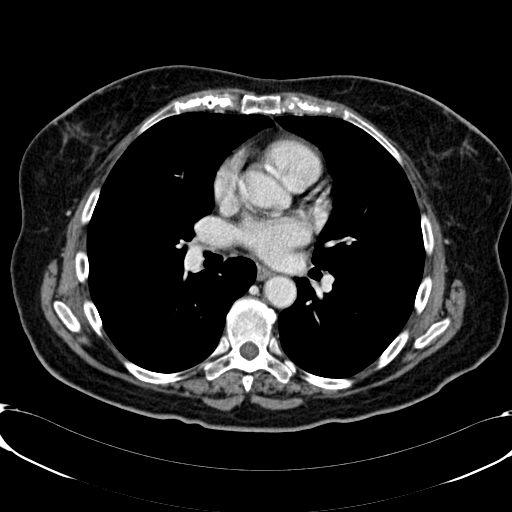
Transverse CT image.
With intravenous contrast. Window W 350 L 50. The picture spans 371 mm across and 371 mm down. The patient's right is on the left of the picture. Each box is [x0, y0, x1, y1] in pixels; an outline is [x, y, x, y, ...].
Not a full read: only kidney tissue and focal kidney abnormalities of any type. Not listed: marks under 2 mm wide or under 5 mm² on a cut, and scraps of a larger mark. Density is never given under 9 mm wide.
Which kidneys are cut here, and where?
This slice is about 10 cm above the level of the kidneys and shows no kidney.
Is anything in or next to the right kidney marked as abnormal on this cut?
No.
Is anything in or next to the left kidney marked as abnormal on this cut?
No.